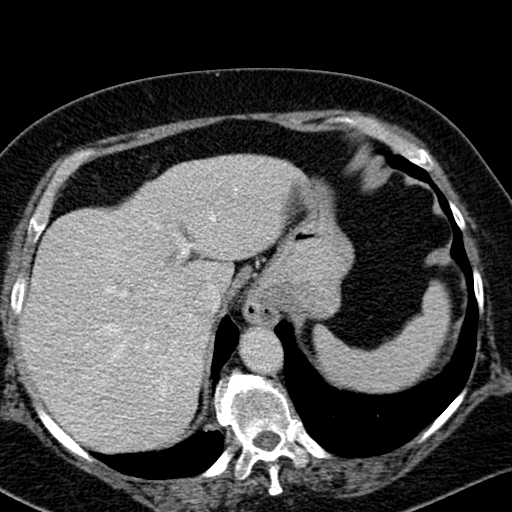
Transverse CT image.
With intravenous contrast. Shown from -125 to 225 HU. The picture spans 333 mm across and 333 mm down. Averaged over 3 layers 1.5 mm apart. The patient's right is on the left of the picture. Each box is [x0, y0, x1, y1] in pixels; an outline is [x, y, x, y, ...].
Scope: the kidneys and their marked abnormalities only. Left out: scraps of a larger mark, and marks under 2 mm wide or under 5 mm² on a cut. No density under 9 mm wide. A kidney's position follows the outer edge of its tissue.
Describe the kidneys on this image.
The slice lies above the level of the kidneys, by about 3 cm; no kidney tissue is cut.